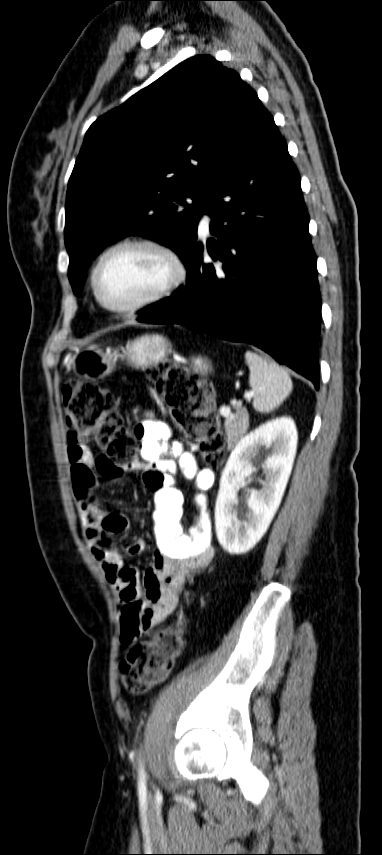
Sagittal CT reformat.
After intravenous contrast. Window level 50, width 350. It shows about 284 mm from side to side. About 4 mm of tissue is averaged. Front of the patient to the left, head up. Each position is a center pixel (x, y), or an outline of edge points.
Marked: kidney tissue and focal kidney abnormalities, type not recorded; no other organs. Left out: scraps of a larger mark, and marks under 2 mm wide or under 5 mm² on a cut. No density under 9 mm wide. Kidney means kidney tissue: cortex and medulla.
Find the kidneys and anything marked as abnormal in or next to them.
Left kidney tissue: outline (283, 416) (291, 418) (295, 422) (298, 431) (298, 446) (295, 461) (293, 463) (292, 471) (287, 485) (285, 487) (283, 497) (281, 499) (280, 506) (276, 511) (276, 514) (273, 517) (268, 529) (251, 550) (245, 554) (229, 554) (218, 542) (214, 524) (215, 502) (222, 470) (228, 461) (230, 454) (241, 438) (265, 422).
The left kidney shows no marked abnormality here.